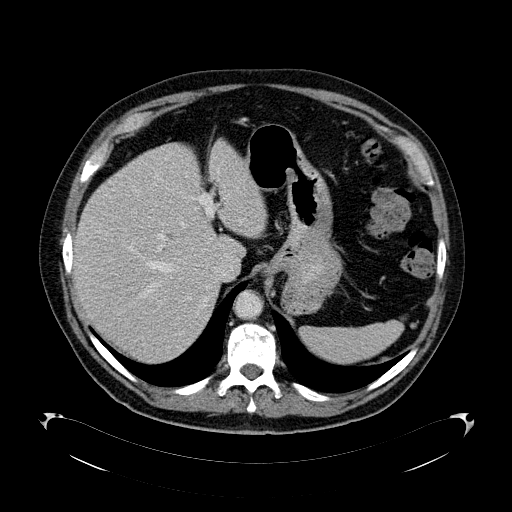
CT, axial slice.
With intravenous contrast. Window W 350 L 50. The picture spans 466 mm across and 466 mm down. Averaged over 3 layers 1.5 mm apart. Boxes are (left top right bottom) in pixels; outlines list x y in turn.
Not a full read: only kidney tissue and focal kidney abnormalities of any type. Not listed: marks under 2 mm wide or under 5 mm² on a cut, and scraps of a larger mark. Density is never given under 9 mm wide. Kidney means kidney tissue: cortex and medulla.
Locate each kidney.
No kidney is on this slice, which lies about 6 cm above the level of the kidneys.
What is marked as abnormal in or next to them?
None.